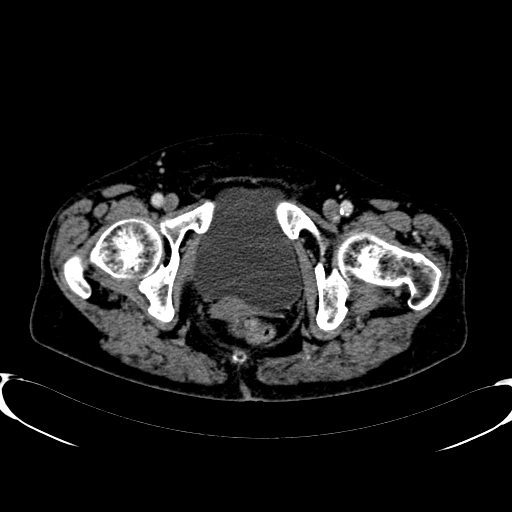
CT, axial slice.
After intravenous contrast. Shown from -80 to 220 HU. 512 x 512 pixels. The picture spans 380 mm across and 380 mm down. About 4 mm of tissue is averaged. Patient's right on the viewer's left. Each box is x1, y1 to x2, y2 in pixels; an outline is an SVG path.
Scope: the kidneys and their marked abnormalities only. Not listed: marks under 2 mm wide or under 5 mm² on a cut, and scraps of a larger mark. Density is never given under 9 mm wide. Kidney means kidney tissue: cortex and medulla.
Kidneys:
This slice is about 14 cm below the level of the kidney and shows no kidney.